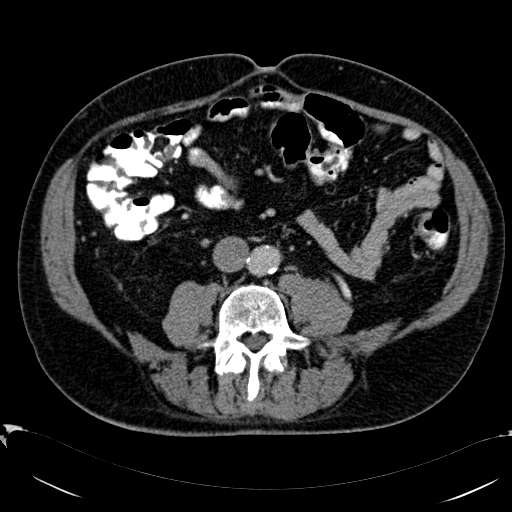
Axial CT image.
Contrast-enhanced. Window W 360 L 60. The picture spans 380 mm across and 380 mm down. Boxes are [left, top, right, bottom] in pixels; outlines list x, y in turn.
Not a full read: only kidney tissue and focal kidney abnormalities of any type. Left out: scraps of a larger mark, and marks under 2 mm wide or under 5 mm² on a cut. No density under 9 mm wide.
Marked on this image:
No kidney is on this slice, which lies less than 3 cm below the level of the kidney.